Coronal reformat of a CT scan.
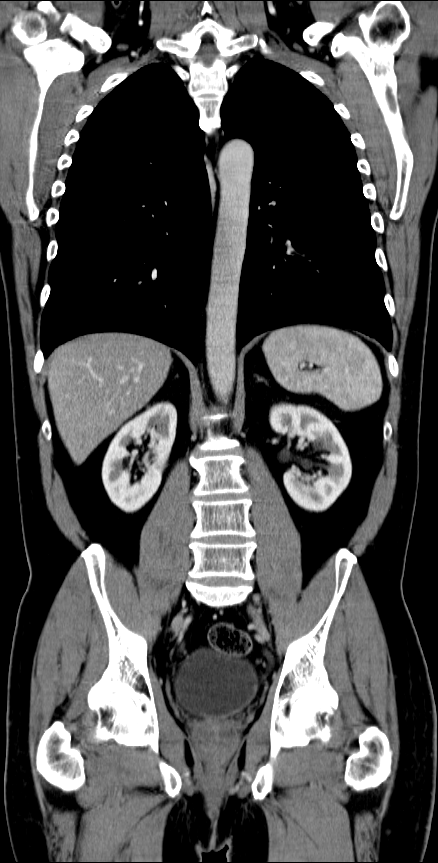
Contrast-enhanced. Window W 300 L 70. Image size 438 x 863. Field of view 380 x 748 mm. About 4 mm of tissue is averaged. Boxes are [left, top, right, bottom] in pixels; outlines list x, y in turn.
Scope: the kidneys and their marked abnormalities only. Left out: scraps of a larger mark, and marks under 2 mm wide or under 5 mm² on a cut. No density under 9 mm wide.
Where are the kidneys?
The right renal parenchyma is at [100, 400, 179, 514]. Left kidney [268, 402, 354, 513].
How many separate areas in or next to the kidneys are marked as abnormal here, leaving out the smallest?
None.
No focal abnormality is marked in either kidney on this image.